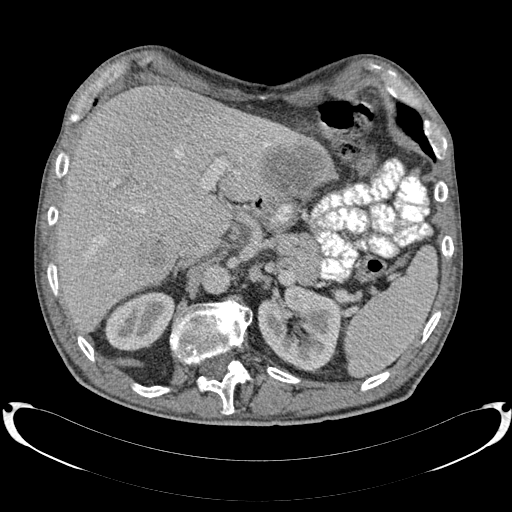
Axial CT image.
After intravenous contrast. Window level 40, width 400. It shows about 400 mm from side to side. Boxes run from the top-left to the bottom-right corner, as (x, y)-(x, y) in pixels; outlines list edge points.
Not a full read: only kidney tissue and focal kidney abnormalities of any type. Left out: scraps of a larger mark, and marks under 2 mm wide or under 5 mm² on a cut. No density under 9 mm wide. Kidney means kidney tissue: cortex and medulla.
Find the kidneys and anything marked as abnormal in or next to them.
Right kidney tissue: outline (150, 293) (163, 293) (166, 296) (172, 298) (174, 302) (174, 311) (172, 317) (170, 318) (169, 323) (166, 325) (163, 333) (148, 346) (139, 347) (136, 349) (119, 349) (113, 346) (109, 342) (108, 336) (106, 335) (106, 326) (108, 325) (110, 316) (124, 303) (131, 301) (134, 298) (144, 296) (145, 294); the slice crosses its upper pole. Left kidney tissue: outline (291, 287) (300, 287) (302, 289) (329, 298) (335, 302) (340, 309) (340, 325) (338, 329) (333, 354) (326, 364) (316, 370) (301, 369) (284, 361) (274, 352) (266, 342) (264, 335) (261, 333) (258, 320) (258, 308) (262, 304) (276, 303) (285, 310) (287, 308) (284, 305) (286, 291).
No lesion is recorded in either kidney on this cut.